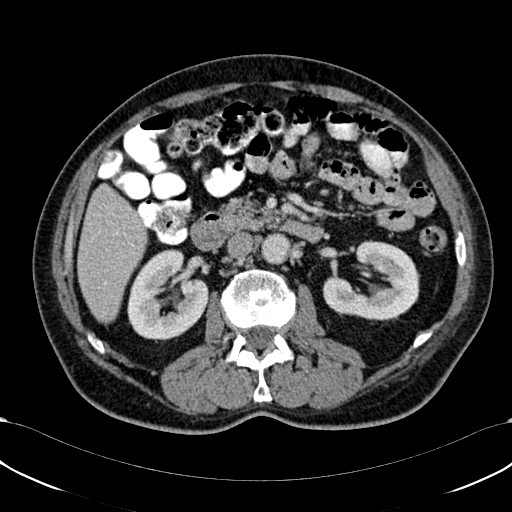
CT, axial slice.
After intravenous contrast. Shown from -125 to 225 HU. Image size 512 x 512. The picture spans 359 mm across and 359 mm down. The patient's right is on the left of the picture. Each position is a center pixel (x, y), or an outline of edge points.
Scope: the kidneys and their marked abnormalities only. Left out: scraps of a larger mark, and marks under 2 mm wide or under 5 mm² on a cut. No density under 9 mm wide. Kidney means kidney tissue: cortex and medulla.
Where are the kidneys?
Right kidney tissue: outline (165, 251) (181, 252) (183, 254) (183, 265) (174, 277) (168, 279) (168, 281) (165, 283) (164, 290) (157, 296) (157, 300) (160, 304) (160, 314) (164, 315) (168, 312) (172, 312) (175, 310) (178, 302) (184, 297) (184, 281) (203, 281) (208, 288) (208, 301) (201, 317) (190, 328) (186, 329) (177, 337) (167, 339) (145, 338) (143, 335) (138, 334) (135, 331) (133, 325) (131, 324) (130, 316) (128, 315) (128, 304) (130, 303) (131, 290) (133, 289) (135, 278) (143, 269) (144, 265) (148, 261) (152, 260) (155, 255). Left kidney tissue: outline (367, 241) (382, 242) (383, 244) (388, 244) (392, 245) (393, 247) (399, 248) (400, 250) (404, 251) (414, 262) (416, 273) (418, 274) (418, 298) (416, 299) (414, 305) (408, 311) (406, 311) (404, 314) (399, 315) (396, 318) (369, 319) (359, 317) (358, 315) (342, 314) (341, 312) (335, 311) (333, 308) (329, 307) (327, 300) (324, 297) (325, 281) (331, 277) (338, 277) (342, 280) (349, 282) (353, 290) (368, 298) (376, 294) (378, 291) (383, 290) (384, 288) (387, 288) (389, 286) (388, 279) (386, 278) (383, 272) (375, 270) (371, 265) (362, 264) (358, 260) (358, 247) (359, 245), cut through its mid portion.
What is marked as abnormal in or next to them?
No focal abnormality is marked in either kidney on this image.